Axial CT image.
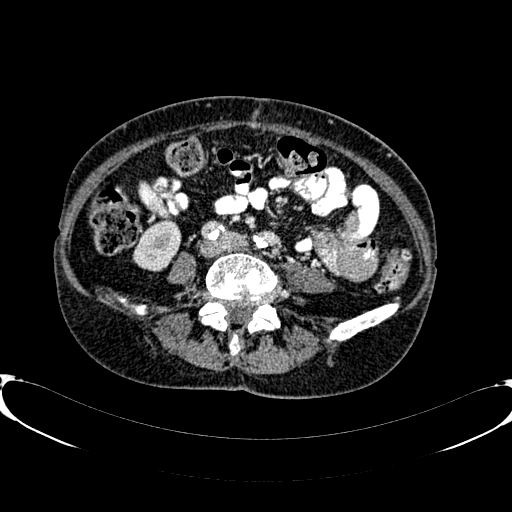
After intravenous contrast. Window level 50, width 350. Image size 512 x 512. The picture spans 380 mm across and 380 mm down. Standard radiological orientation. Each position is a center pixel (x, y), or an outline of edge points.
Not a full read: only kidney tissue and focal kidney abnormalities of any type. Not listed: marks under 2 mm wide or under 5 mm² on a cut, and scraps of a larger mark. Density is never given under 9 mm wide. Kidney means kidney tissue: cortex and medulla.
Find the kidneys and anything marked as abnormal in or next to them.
Right kidney tissue: outline (163, 221) (172, 221) (175, 222) (176, 225) (178, 225) (179, 231) (181, 232) (181, 243) (179, 244) (177, 253) (172, 257) (170, 263) (166, 268) (164, 268) (162, 271) (150, 271) (149, 269) (147, 270) (145, 268) (140, 267) (136, 263) (135, 251) (137, 245) (140, 242) (140, 238) (143, 236) (143, 234) (151, 226), at the level of its lower third. The left kidney is not seen on this cut.
No focal abnormality is marked in the right kidney on this image.